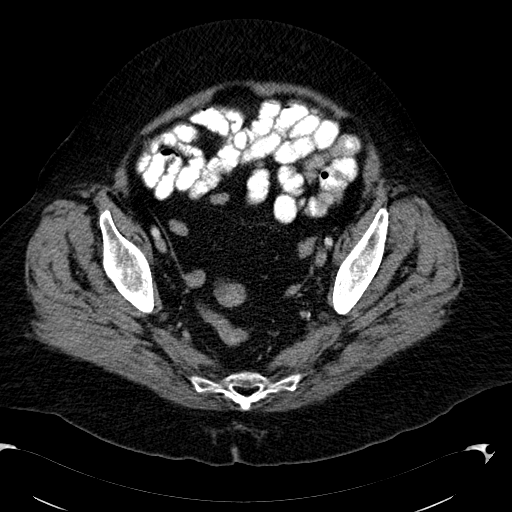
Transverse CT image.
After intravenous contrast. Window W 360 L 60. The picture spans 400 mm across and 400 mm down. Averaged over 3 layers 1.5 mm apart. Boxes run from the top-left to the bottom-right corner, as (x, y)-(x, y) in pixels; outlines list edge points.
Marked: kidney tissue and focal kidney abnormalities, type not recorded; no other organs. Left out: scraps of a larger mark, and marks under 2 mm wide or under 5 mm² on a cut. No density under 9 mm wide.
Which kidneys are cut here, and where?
No kidney is on this slice, which lies about 13 cm below the level of the kidneys.
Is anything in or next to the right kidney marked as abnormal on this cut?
No.
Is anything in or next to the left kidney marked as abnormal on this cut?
No.